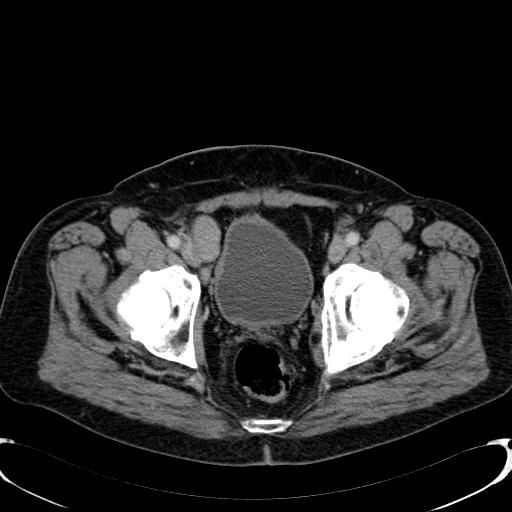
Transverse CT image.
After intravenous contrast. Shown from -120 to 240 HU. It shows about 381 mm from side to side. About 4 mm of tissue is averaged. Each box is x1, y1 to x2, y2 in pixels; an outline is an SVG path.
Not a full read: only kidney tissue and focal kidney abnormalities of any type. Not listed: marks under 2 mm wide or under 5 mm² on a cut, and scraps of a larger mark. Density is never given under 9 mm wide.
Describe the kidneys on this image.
No kidney is on this slice, which lies roughly 16 cm below the level of the kidneys.